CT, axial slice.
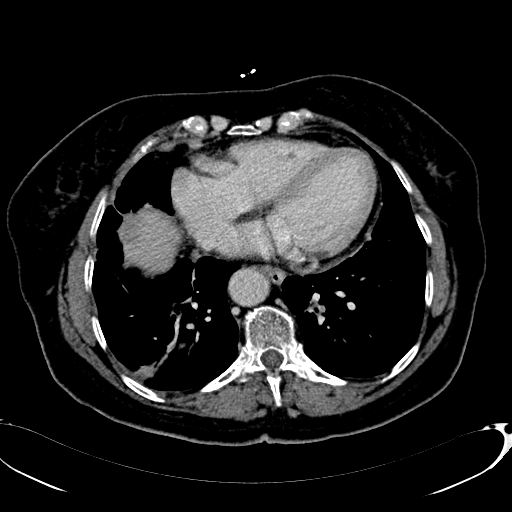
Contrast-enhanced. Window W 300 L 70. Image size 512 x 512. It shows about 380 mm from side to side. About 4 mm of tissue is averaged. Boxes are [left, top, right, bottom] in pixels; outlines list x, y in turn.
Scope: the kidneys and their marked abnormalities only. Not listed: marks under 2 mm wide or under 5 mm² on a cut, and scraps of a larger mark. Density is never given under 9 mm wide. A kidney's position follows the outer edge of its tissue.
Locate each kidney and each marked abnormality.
No kidney is on this slice, which lies roughly 8 cm above the level of the kidneys.